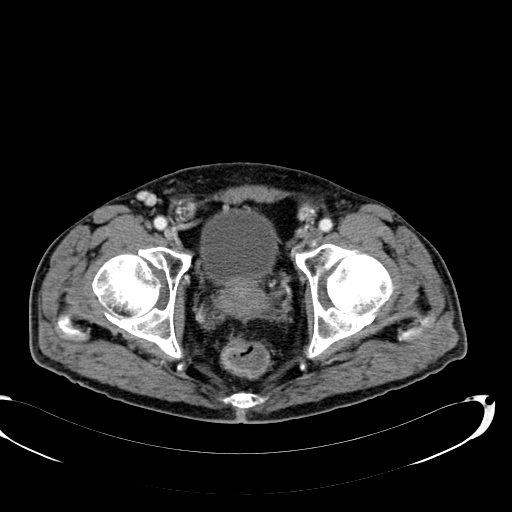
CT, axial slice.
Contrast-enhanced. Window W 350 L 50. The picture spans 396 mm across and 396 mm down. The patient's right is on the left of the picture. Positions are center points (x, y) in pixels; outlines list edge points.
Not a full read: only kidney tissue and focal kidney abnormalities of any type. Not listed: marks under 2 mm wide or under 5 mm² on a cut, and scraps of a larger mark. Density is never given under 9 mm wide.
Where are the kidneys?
The slice lies below the level of the kidney, by roughly 16 cm; no kidney tissue is cut.
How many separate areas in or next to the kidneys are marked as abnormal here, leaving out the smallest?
None.